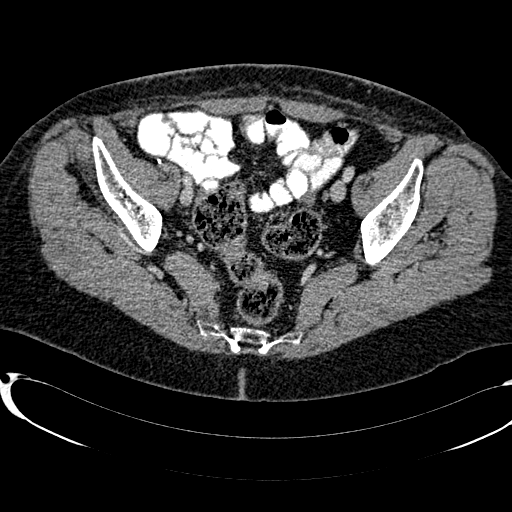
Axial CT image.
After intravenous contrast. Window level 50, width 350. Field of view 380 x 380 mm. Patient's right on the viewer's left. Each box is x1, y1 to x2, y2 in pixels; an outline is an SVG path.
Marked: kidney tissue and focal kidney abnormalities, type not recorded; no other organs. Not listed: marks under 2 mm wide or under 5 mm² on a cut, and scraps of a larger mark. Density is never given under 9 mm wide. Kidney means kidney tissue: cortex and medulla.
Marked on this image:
This slice is about 9 cm below the level of the kidneys and shows no kidney.